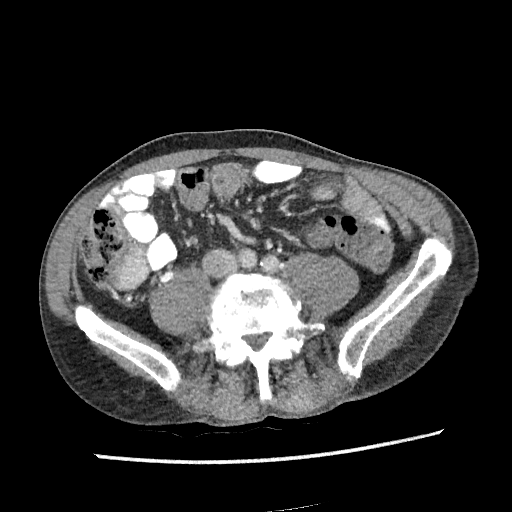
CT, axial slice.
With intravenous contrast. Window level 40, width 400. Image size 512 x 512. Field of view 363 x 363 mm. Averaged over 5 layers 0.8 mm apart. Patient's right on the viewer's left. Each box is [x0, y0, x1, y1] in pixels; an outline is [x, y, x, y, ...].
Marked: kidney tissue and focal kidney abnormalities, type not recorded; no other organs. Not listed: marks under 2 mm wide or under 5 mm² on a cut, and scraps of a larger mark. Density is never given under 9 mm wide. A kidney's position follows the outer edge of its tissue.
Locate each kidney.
No kidney is on this slice, which lies less than 3 cm below the level of the kidneys.
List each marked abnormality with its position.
None.